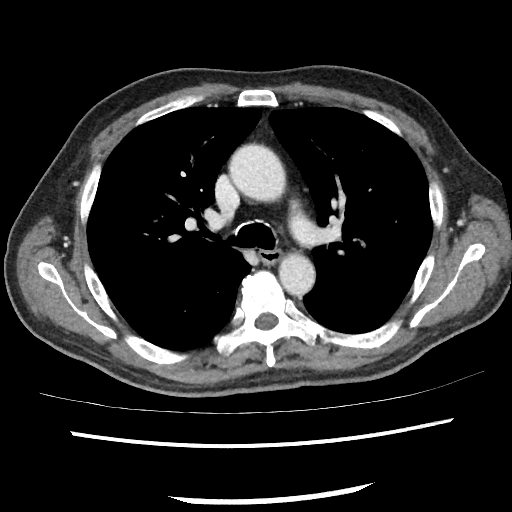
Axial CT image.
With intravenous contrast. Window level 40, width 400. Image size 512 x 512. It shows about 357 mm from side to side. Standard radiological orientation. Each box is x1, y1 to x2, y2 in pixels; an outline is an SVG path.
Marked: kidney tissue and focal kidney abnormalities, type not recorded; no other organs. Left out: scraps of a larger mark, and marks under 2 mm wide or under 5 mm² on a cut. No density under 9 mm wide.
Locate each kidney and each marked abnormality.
No kidney is on this slice, which lies roughly 16 cm above the level of the kidneys.